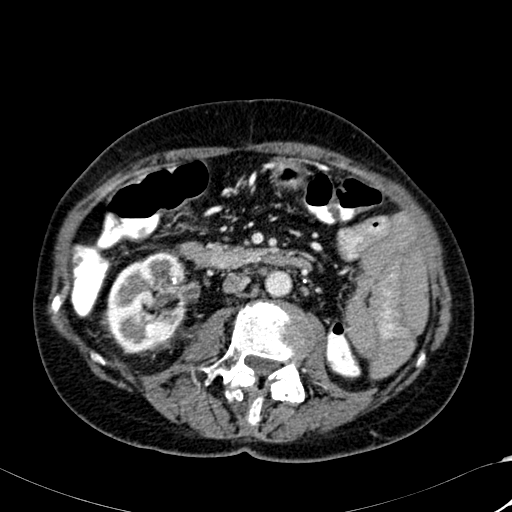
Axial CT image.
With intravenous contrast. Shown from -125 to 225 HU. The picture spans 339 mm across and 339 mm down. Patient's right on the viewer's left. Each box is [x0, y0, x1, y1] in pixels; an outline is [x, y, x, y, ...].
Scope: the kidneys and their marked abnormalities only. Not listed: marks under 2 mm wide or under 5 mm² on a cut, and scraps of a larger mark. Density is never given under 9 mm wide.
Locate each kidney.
The right renal parenchyma is at [107, 251, 187, 355]. The left kidney is absent.
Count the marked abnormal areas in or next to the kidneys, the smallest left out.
None.
No focal abnormality is marked in the right kidney on this image.